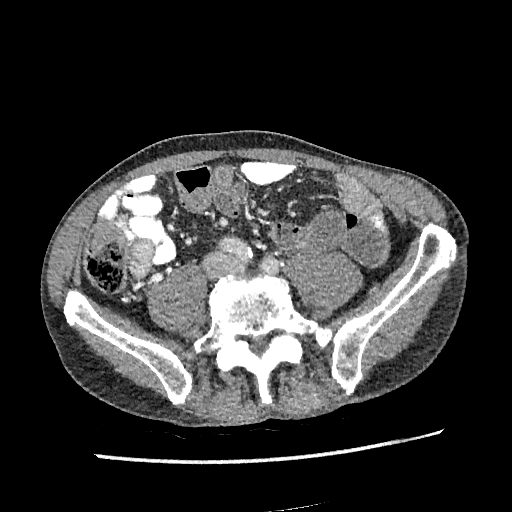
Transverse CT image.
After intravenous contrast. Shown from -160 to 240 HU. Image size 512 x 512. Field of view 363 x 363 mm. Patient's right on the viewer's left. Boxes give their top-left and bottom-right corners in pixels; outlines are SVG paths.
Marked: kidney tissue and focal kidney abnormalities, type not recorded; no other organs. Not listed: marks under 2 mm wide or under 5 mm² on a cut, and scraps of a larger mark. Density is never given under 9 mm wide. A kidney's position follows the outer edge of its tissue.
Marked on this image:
No kidney is on this slice, which lies less than 3 cm below the level of the kidneys.